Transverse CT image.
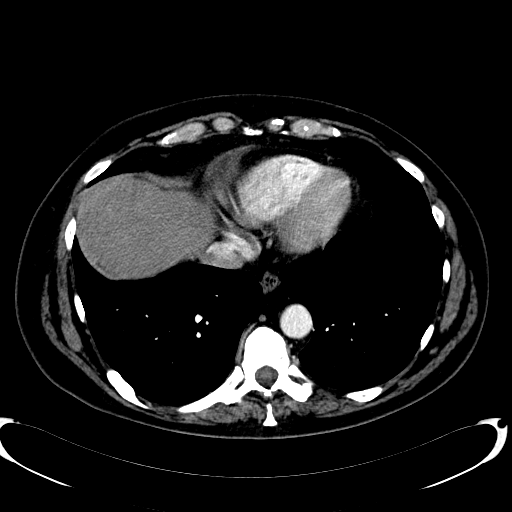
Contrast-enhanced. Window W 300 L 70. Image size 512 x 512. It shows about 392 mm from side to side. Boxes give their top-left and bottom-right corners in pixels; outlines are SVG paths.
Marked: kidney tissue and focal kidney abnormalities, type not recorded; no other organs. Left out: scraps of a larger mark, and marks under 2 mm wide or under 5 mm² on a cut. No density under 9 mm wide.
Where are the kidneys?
This slice is about 8 cm above the level of the kidneys and shows no kidney.
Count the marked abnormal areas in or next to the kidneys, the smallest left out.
None.